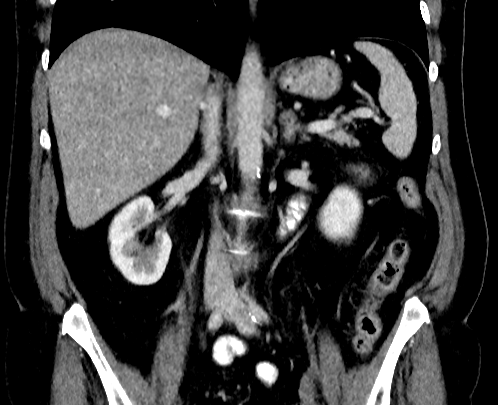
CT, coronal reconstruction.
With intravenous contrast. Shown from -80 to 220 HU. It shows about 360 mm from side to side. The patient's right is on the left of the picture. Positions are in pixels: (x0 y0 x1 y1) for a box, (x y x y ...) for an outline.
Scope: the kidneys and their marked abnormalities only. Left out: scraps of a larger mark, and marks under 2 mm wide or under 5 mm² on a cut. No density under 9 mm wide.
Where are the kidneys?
Right kidney tissue: (107 194 173 287). The left renal parenchyma is at (318 186 363 241).
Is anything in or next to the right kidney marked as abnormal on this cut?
No. No focal abnormality is recorded in the right kidney on this cut.
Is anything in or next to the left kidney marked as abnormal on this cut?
No. The left kidney shows no marked focal abnormality here.